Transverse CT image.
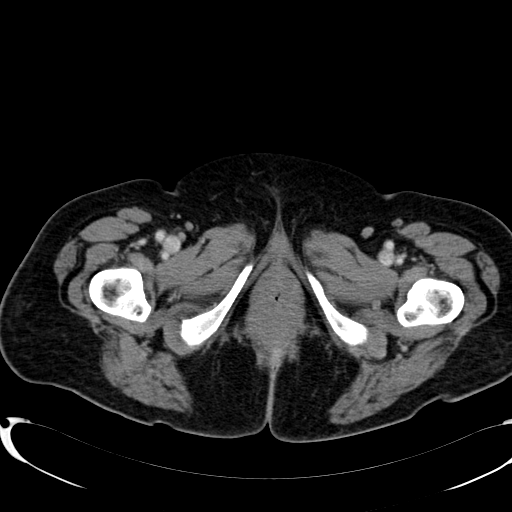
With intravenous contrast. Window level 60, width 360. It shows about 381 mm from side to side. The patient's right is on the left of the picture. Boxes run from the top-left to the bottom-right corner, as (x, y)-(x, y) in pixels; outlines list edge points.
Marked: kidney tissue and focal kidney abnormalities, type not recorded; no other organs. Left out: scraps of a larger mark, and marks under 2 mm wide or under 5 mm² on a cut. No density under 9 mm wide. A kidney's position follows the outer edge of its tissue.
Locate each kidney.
No kidney is on this slice, which lies about 21 cm below the level of the kidneys.
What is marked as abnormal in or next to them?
None.